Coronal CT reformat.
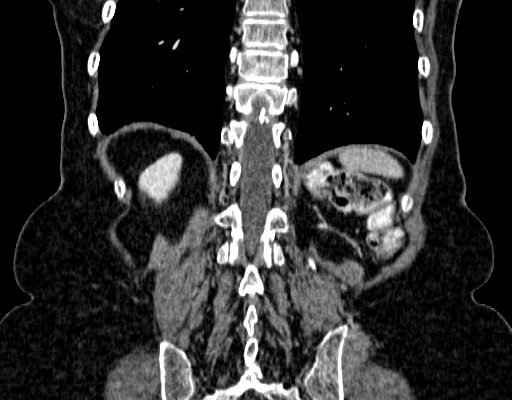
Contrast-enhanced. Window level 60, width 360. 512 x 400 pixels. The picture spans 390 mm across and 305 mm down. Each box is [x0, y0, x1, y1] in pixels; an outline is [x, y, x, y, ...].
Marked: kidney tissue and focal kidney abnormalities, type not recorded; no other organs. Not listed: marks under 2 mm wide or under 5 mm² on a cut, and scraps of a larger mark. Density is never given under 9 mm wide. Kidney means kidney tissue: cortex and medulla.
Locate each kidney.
Right kidney tissue: outline [168, 154, 179, 154, 182, 160, 179, 179, 175, 187, 162, 203, 153, 203, 149, 199, 143, 199, 139, 195, 139, 177, 145, 169, 147, 169, 160, 158]. No left kidney on this image.
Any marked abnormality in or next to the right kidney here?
No. The right kidney shows no marked focal lesion here.
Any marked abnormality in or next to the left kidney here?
No.